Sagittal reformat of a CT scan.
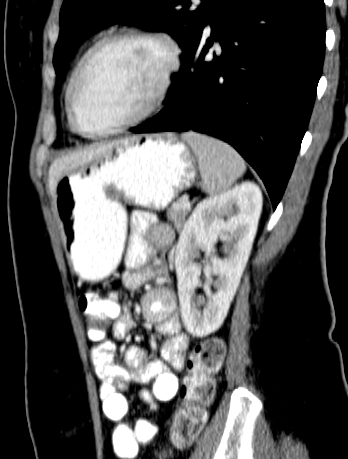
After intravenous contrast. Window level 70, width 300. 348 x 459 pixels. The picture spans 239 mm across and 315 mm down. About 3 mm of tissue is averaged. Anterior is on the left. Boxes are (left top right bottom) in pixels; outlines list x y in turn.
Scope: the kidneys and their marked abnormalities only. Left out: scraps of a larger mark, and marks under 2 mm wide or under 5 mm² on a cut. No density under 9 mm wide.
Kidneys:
Left kidney (172 179 265 339).